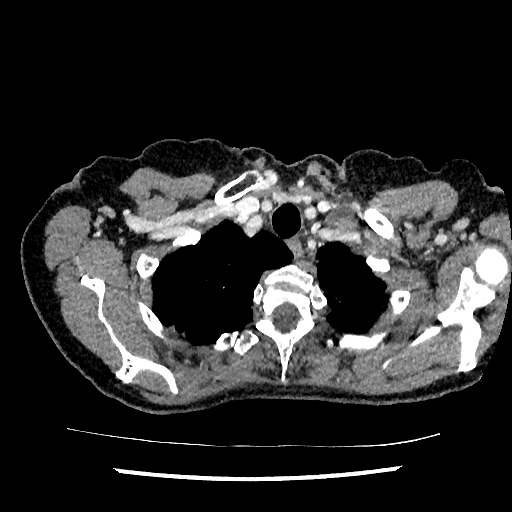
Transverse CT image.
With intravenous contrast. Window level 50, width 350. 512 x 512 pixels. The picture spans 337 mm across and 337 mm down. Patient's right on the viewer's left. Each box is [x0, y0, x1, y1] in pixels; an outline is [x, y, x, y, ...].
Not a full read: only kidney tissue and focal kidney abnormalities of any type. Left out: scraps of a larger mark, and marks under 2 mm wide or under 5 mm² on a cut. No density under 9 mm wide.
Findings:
This slice is roughly 25 cm above the level of the kidneys and shows no kidney.